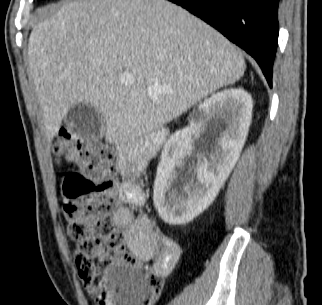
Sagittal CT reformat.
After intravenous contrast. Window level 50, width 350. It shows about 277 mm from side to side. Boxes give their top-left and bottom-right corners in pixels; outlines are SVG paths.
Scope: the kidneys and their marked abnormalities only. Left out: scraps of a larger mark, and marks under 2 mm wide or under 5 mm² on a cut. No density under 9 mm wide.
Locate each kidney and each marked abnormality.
Right kidney tissue: outline M232 87H240L249 94L253 100V109L251 111V119L246 137V143L243 146L231 173L219 191L218 195L213 200L212 204L200 216H198L190 223H187L185 225H169L167 223H164L155 209L153 202V190L157 167L161 159L165 141L169 138L171 134H173L179 129H183L188 125L189 120L194 122H198L200 120V118L203 115V111L199 108L200 103L208 97H210L212 94H216L222 90L230 89Z.
Lesion of the right kidney, anterior part, 16 x 12 mm, at x1=188 y1=104 x2=204 y2=123; average density 25 HU, hypodense to the adjacent parenchyma (90 HU).